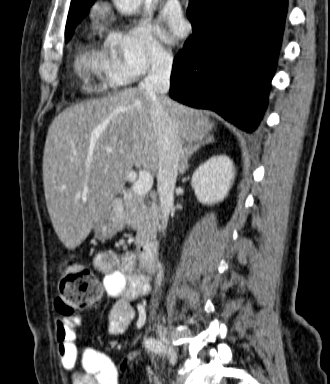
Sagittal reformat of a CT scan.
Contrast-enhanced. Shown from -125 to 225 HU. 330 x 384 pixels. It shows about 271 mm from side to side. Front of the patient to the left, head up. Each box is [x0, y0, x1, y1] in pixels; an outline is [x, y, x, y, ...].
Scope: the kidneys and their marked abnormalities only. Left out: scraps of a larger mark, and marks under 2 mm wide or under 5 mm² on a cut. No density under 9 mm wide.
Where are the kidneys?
Right kidney tissue: outline [218, 155, 230, 158, 229, 159, 231, 161, 233, 170, 232, 185, 222, 199, 211, 205, 206, 205, 198, 196, 193, 185, 193, 179, 199, 168].
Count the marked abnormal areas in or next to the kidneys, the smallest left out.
None.
The right kidney shows no marked focal lesion here.